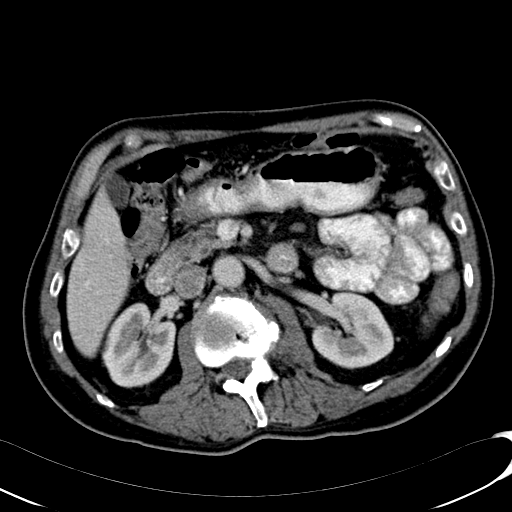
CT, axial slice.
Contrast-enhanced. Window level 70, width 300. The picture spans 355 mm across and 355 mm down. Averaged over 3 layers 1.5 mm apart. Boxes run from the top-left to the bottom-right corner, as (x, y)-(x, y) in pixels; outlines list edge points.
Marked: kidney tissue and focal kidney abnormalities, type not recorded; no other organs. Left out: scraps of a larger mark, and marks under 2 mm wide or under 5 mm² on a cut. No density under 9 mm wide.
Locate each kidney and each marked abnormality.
Right kidney (103, 302)-(176, 388). Left kidney tissue: (310, 292)-(396, 369); the slice crosses its interpolar region.
No abnormality is recorded in either kidney on this cut.